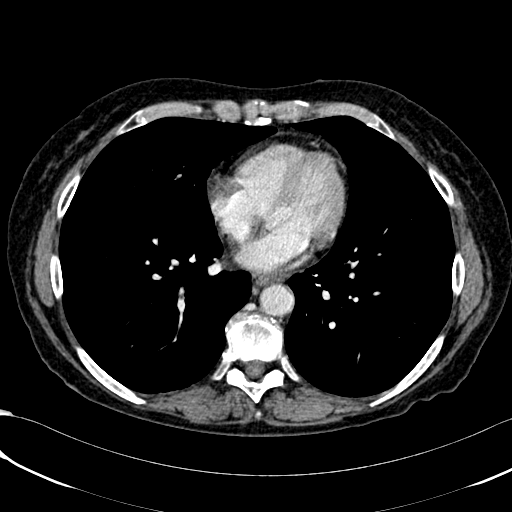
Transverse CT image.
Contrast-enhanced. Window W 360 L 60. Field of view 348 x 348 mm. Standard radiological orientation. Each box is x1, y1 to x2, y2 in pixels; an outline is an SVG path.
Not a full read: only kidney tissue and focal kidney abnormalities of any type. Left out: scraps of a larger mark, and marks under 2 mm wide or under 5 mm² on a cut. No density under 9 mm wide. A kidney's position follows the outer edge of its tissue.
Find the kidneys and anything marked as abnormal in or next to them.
This slice is roughly 10 cm above the level of the kidneys and shows no kidney.